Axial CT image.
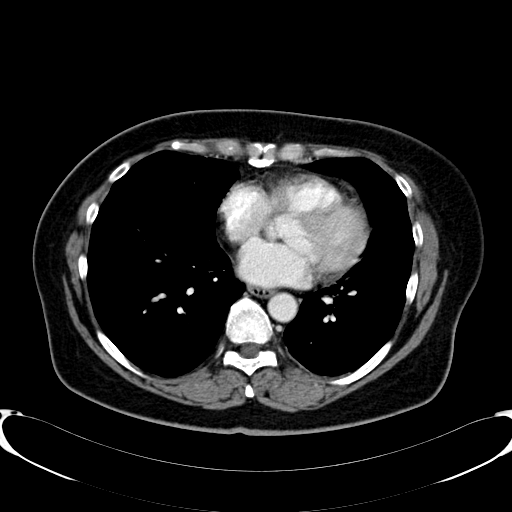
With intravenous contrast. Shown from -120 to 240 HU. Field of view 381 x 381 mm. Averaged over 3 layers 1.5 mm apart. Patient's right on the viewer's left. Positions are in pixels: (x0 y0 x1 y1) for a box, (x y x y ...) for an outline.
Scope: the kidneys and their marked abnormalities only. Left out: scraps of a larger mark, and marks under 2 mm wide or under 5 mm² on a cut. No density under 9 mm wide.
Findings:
This slice is about 11 cm above the level of the kidneys and shows no kidney.